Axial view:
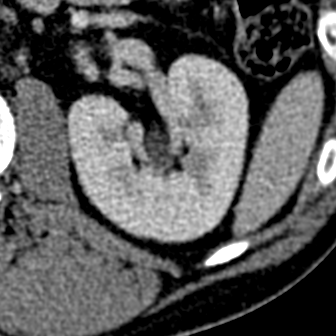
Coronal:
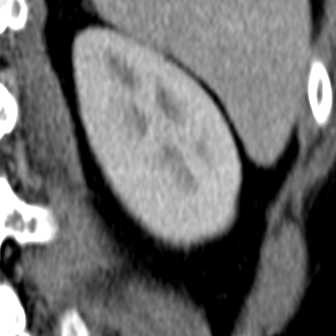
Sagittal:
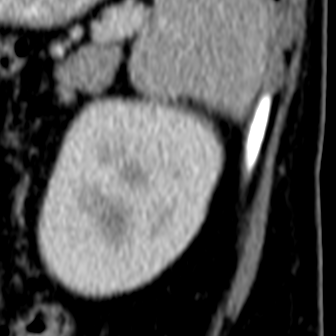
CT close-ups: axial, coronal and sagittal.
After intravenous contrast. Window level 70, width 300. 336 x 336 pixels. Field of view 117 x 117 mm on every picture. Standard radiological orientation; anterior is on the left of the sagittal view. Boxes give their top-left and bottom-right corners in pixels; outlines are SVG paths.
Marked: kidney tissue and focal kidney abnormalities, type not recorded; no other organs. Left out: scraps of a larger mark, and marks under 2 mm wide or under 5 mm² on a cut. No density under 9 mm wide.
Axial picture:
Left kidney tissue: x1=63 y1=54 x2=250 y2=245.
No focal abnormality is marked in the left kidney on this image.
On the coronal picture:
The left renal parenchyma is at x1=71 y1=26 x2=245 y2=246.
No focal abnormality is marked in the left kidney on this image.
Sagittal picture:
Left kidney tissue: x1=35 y1=97 x2=225 y2=297.
No lesion is recorded in the left kidney on this cut.